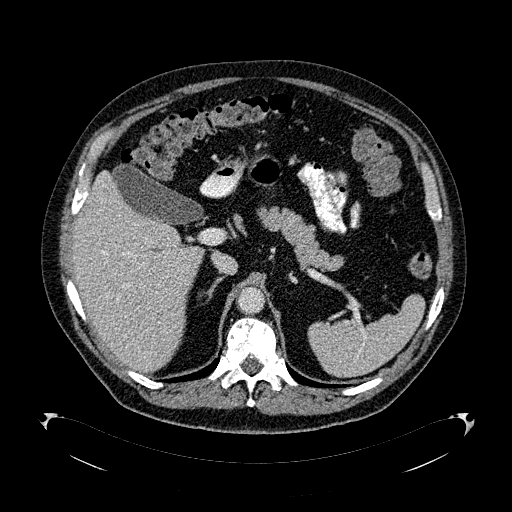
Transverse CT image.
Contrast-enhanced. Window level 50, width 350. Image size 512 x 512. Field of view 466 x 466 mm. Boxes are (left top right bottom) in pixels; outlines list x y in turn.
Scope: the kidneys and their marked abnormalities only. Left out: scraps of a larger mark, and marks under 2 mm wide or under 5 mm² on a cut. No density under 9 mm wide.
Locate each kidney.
This slice is roughly 3 cm above the level of the kidneys and shows no kidney.
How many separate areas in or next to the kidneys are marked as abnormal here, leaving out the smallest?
None.